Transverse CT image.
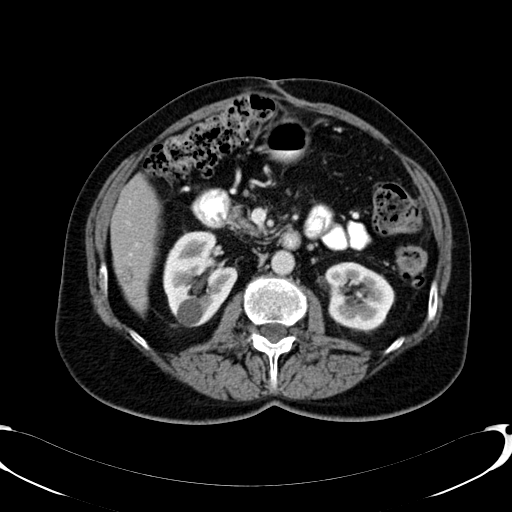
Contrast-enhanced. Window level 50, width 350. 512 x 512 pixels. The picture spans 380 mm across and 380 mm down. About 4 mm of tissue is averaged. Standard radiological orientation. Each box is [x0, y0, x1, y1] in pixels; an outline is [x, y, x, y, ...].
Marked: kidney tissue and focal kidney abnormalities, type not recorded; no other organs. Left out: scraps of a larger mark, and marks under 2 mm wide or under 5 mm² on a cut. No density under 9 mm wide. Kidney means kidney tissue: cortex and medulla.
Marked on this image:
Right kidney tissue: in two parts, outline [193, 232, 210, 233, 215, 237, 216, 242, 214, 248, 207, 256, 200, 273, 195, 277, 191, 285, 189, 289, 193, 296, 191, 298, 186, 299, 179, 306, 177, 311, 177, 318, 168, 304, 168, 298, 164, 288, 164, 272, 167, 259, 171, 250, 178, 241, 186, 235, 188, 235, 189, 233] and outline [226, 268, 237, 270, 237, 280, 235, 281, 232, 289, 230, 290, 227, 299, 208, 322, 203, 325, 195, 326, 194, 324, 197, 323, 203, 315, 203, 308, 200, 300, 196, 297, 204, 294, 206, 290, 206, 284, 211, 272, 219, 270, 221, 271]; the slice crosses its middle third. Left kidney tissue: outline [347, 262, 360, 264, 363, 267, 371, 269, 372, 271, 376, 272, 378, 275, 383, 276, 392, 288, 394, 293, 394, 303, 392, 304, 391, 309, 389, 310, 384, 322, 376, 329, 358, 330, 353, 329, 352, 327, 341, 325, 340, 323, 334, 321, 329, 313, 331, 287, 326, 280, 327, 269, 333, 267, 334, 265].
- The right kidney has a focal lesion of 23 x 19 mm, posterior part, at [176, 295, 204, 327]; about 15 HU inside, close to water in density, lower than the kidney tissue beside it (about 155 HU).
- Focal lesion of the left kidney, at [348, 297, 356, 307]; seen only at its margin on this cut.